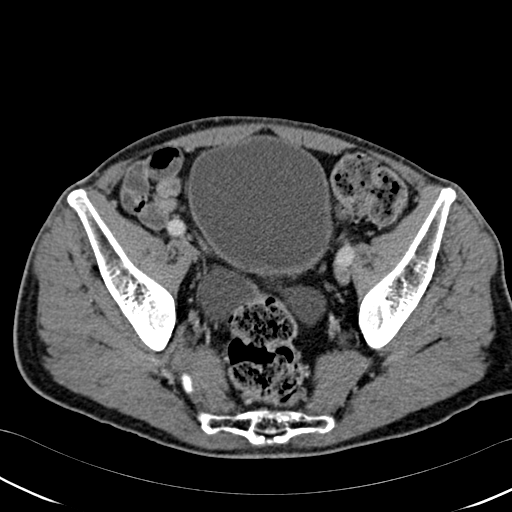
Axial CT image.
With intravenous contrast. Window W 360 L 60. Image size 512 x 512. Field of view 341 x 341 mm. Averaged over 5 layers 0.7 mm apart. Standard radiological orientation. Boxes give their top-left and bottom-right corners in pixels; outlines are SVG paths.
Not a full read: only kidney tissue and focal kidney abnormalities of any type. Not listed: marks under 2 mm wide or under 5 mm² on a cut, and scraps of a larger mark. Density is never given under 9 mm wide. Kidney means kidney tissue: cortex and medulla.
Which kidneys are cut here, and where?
The slice lies below the level of the kidneys, by about 13 cm; no kidney tissue is cut.
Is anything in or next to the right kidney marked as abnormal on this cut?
No.
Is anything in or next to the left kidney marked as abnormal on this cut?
No.